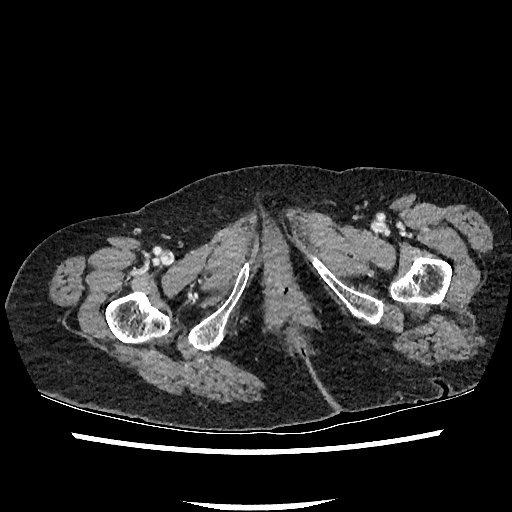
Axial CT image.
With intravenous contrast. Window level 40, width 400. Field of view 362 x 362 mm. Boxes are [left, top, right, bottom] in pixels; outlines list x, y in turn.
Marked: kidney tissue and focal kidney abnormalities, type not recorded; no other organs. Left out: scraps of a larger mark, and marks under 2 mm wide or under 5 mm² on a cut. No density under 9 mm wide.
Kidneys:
No kidney is on this slice, which lies about 21 cm below the level of the kidneys.